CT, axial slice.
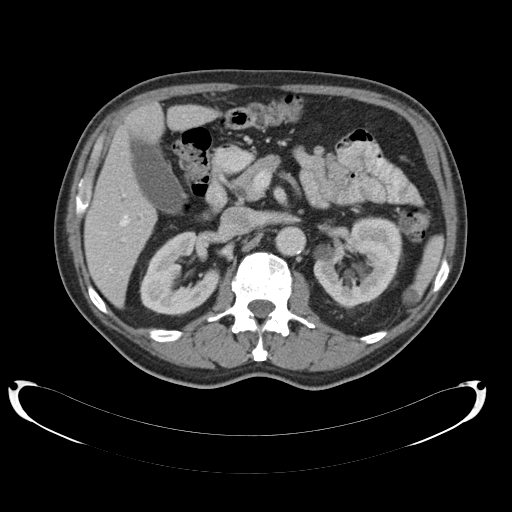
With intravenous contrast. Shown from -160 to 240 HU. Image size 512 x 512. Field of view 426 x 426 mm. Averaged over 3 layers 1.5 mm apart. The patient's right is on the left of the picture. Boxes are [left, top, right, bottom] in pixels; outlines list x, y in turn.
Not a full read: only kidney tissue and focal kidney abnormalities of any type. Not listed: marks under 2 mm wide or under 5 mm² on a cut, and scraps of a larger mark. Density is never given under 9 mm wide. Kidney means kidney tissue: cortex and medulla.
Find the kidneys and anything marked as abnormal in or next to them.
The right renal parenchyma is at [139, 230, 221, 317], cut through its interpolar region. Left kidney tissue: outline [368, 219, 382, 219, 391, 222, 397, 227, 401, 238, 400, 257, 396, 271, 390, 283, 380, 295, 367, 302, 353, 306, 346, 306, 335, 300, 328, 293, 322, 284, 316, 279, 314, 274, 315, 261, 328, 261, 332, 258, 336, 251, 337, 261, 334, 264, 333, 267, 343, 284, 347, 287, 355, 287, 362, 283, 371, 273, 373, 268, 367, 257, 355, 248, 352, 234, 353, 227, 357, 222].
| Finding and side | Description | Size on this cut | Attenuation | Position |
|---|---|---|---|---|
| focal lesion, left kidney | medial part | 20 by 16 mm | average density 15 HU, hypodense to the adjacent parenchyma (90 HU) | [311, 242, 336, 262] |
The right kidney shows no marked focal lesion here.